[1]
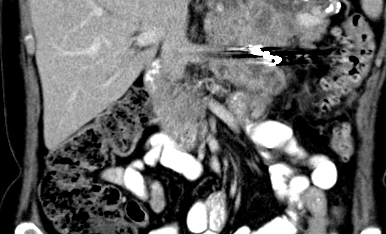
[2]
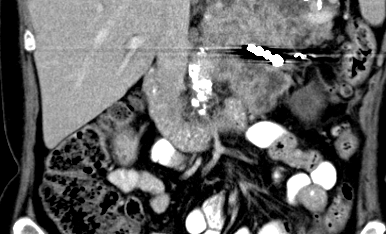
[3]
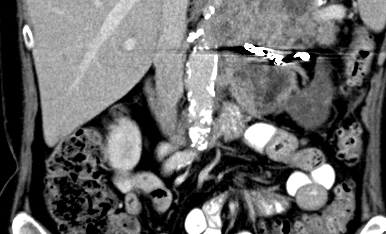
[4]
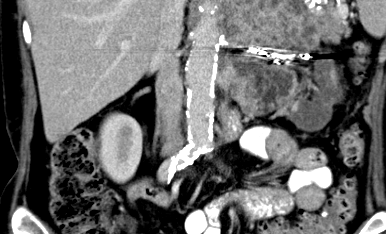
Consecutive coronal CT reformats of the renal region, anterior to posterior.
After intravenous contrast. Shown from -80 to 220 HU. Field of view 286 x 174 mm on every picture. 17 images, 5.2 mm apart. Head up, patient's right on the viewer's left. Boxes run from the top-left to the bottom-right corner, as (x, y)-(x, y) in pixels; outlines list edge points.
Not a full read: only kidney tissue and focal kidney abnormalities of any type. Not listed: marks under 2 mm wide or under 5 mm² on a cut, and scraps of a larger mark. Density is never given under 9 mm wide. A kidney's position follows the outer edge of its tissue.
The right kidney comes into view on image 2. On image 4, right kidney (97, 111)-(145, 185). Lesion of the right kidney, seen on image 2, (122, 155)-(127, 161); under 5 mm on this cut.
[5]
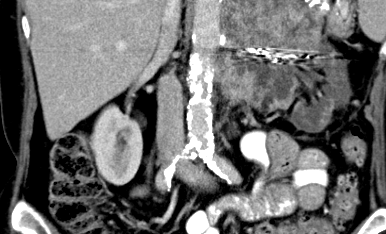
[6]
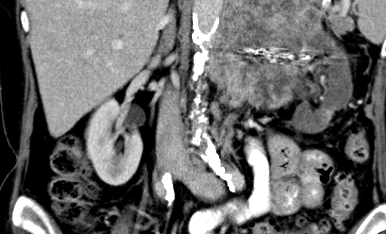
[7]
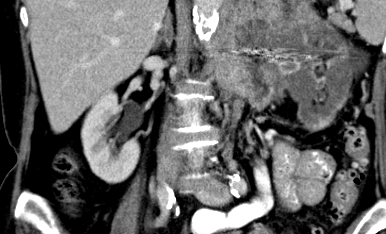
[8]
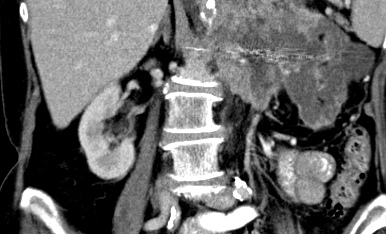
Image 6: right kidney (84, 96)-(145, 188). Images 5 to 8: no lesion recorded.
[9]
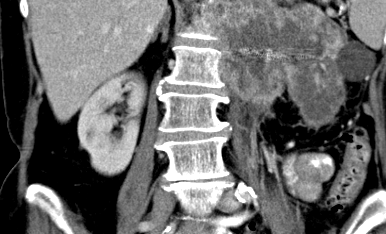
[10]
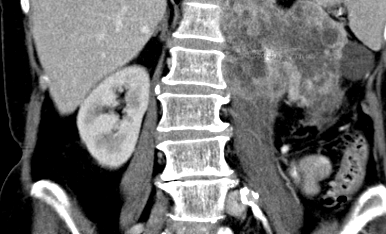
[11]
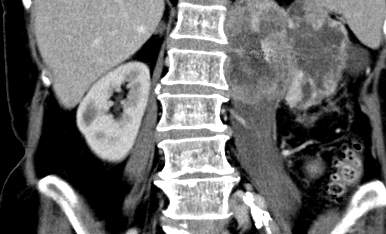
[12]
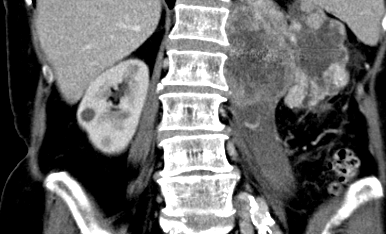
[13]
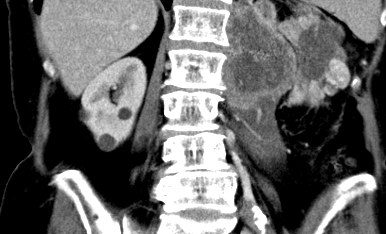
On image 13, right kidney outline (124, 57) (138, 57) (140, 59) (146, 70) (147, 82) (142, 103) (136, 115) (132, 129) (128, 136) (115, 147) (116, 141) (108, 134) (105, 134) (96, 140) (95, 134) (86, 123) (90, 115) (88, 112) (83, 110) (82, 95) (84, 93) (86, 86) (93, 78). Lesion of the right kidney, posterolateral mid portion, 12 mm, on images 10 to 13, widest on image 12 at (79, 107)-(97, 123); mean about 30 HU, darker than the nearby kidney tissue (about 140 HU). A further lesion on the right goes on past image 13.
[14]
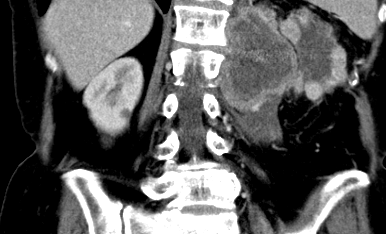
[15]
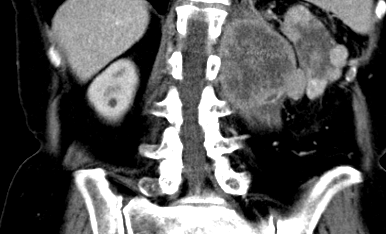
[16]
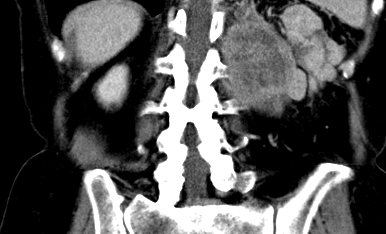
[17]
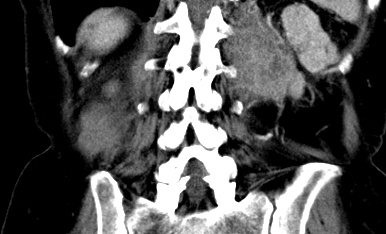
Image 15: right kidney (86, 56)-(140, 124). The right kidney has a lesion of 14 mm, posterior mid portion, on images 13 to 14, widest on image 13 at (97, 133)-(117, 152); average density 20 HU, near water density. The right kidney has a lesion of 11 mm, posteromedial part, at the junction of the mid portion and upper pole, seen from image 12 to 14; on image 13 it is at (117, 106)-(133, 121); average density 5 HU, close to water in density, lower than the kidney tissue beside it (about 140 HU). Lesion of the right kidney, posterior upper pole, 7 mm, seen on image 15, (107, 97)-(118, 108). Right kidney: last seen on image 16.
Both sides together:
The right kidney measures about 11 cm from pole to pole (tissue volume about 120 mL), with five marked lesions.
There is no left kidney.